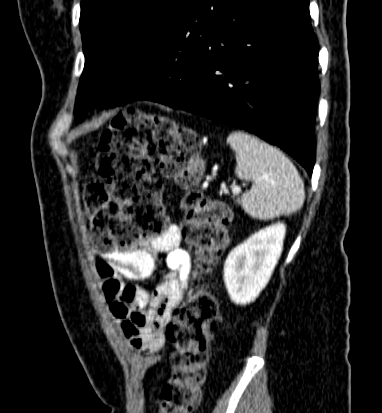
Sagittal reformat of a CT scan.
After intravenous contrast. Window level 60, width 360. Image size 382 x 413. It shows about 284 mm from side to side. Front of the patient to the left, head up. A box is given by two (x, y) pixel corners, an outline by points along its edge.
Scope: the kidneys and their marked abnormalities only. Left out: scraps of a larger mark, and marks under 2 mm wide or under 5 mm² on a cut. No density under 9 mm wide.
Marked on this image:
Left kidney tissue: outline (275, 222) (284, 222) (287, 226) (285, 231) (283, 251) (279, 259) (279, 262) (277, 263) (276, 268) (264, 290) (253, 302) (240, 306) (233, 302) (230, 298) (226, 290) (225, 284) (223, 282) (223, 265) (225, 263) (225, 260) (230, 251) (238, 244) (243, 242) (250, 234) (257, 230) (260, 230) (265, 226) (270, 226).
The left kidney shows no marked focal abnormality here.